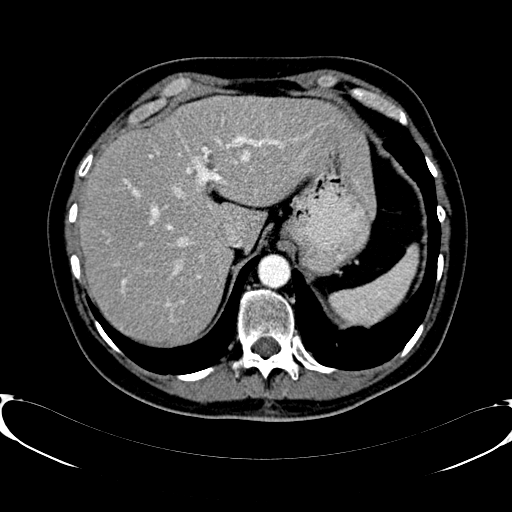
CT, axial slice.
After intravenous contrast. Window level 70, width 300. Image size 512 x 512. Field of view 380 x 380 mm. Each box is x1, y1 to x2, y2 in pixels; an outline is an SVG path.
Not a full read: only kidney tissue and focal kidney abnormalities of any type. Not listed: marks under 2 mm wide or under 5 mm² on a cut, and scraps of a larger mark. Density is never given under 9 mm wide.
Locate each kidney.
The slice lies above the level of the kidneys, by roughly 4 cm; no kidney tissue is cut.
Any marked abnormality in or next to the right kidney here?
No.
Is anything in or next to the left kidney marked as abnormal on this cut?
No.